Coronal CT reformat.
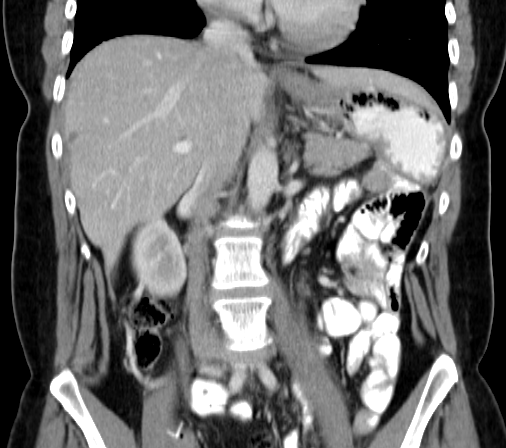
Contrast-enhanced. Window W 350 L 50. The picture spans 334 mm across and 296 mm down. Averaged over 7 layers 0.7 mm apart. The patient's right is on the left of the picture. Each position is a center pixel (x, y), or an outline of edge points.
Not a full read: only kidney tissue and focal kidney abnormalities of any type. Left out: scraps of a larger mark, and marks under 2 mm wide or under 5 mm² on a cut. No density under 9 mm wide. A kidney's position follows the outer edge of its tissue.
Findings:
Right kidney tissue: outline (156, 218) (164, 219) (174, 232) (181, 246) (186, 261) (185, 281) (178, 290) (176, 295) (171, 298) (158, 298) (154, 296) (139, 281) (139, 277) (132, 264) (134, 257) (134, 241) (136, 235) (147, 222). No left kidney on this image.
The right kidney shows no marked focal lesion here.